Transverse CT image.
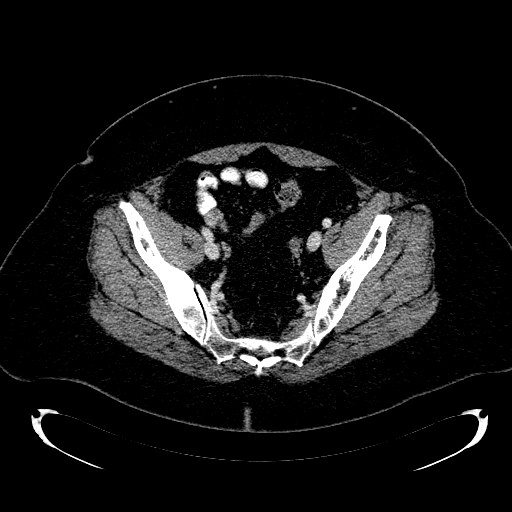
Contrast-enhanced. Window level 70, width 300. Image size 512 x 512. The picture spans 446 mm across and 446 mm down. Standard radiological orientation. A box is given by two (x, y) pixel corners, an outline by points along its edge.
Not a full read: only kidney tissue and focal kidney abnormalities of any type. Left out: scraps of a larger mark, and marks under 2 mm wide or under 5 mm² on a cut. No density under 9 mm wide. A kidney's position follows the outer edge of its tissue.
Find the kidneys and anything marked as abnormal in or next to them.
No kidney is on this slice, which lies about 10 cm below the level of the kidneys.